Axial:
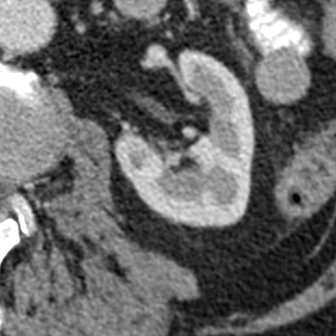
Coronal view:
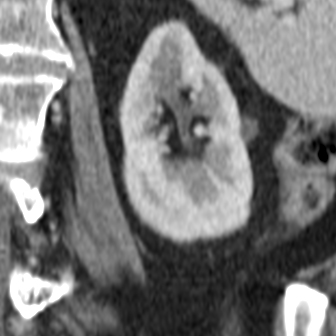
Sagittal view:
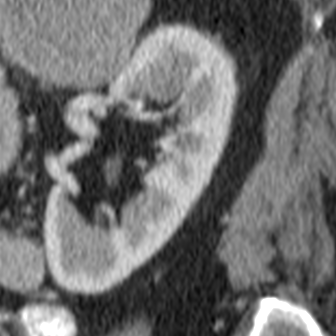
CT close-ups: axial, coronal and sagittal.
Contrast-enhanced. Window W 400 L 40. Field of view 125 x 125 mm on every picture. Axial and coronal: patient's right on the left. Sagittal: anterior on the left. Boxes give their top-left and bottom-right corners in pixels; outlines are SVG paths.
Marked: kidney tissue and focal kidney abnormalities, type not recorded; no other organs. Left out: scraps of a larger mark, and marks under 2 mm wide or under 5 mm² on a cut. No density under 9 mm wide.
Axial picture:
Left kidney tissue: outline M188 51H196L198 53L208 55L218 60L233 73V75L240 82L248 99L251 117L253 119L255 152L251 158V194L246 202L244 213L233 222H228L220 226L184 224L182 222H175L161 216L142 200L134 185L123 174V170L116 156V148L119 140L129 130L133 135L140 138L159 153L166 155L172 161H184L188 158L194 147L211 132L212 123L214 121V109L209 98L203 92H193L181 76L179 58Z, cut through its interpolar region.
No focal abnormality is marked in the left kidney on this image.
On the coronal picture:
Left kidney tissue: outline M171 20H176L186 25L196 39L199 50L202 54L221 70L235 96L244 129V138L246 141V149L251 165V175L253 179V200L249 210L246 227L222 236L205 239H176L149 228L136 212L131 202L123 176V139L119 127V114L125 89L134 60L142 45L146 42L158 24L166 23Z.
No focal abnormality is marked in the left kidney on this image.
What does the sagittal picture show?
Left kidney tissue: outline M162 23H180L185 26L195 28L205 37L214 41L224 51L237 69L238 90L232 107V115L226 133V142L220 159L214 168L206 187L177 230L143 265L128 275L117 286L100 293L84 294L78 290H67L59 286L54 281L52 273L47 265V258L45 254V245L42 232L51 191L55 188L64 189L71 203L81 211L92 225L108 227L121 219L122 207L145 187L149 170L164 160L171 153L179 140V115L173 108L150 97L110 95L112 82L123 70L140 44Z.
No lesion is recorded in the left kidney on this cut.